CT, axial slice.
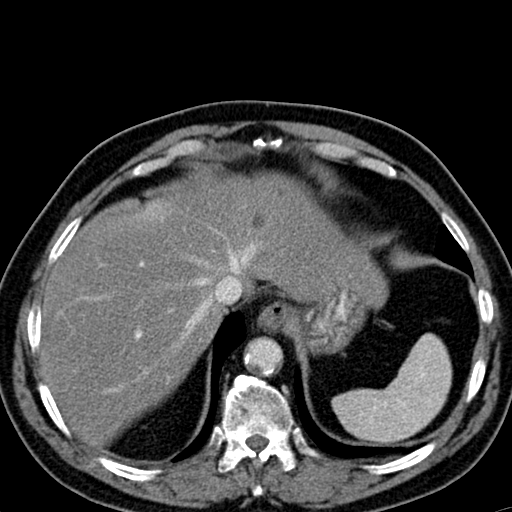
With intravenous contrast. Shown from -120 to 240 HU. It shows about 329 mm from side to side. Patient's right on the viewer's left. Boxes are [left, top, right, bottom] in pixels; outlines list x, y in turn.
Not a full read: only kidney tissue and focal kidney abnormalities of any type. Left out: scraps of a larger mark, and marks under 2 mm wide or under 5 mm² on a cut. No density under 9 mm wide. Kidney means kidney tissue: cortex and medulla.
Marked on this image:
This slice is less than 3 cm above the level of the kidneys and shows no kidney.